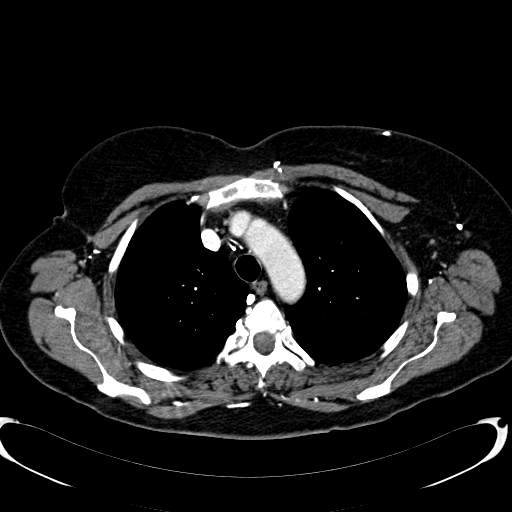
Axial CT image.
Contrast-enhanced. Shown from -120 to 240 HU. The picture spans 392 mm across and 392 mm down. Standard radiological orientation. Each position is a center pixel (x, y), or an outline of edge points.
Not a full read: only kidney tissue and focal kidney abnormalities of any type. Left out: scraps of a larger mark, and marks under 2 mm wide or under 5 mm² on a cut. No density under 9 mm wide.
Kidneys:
The slice lies above the level of the kidneys, by roughly 23 cm; no kidney tissue is cut.